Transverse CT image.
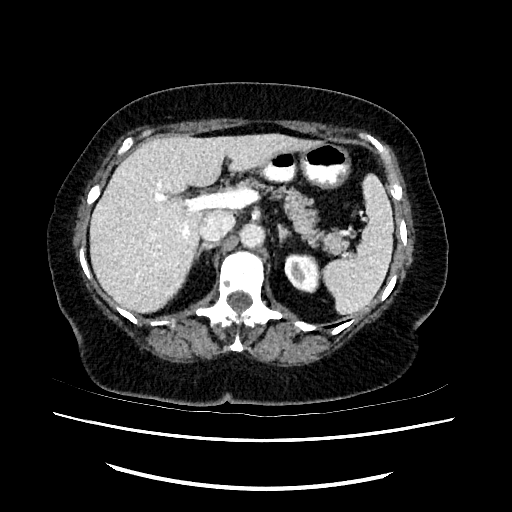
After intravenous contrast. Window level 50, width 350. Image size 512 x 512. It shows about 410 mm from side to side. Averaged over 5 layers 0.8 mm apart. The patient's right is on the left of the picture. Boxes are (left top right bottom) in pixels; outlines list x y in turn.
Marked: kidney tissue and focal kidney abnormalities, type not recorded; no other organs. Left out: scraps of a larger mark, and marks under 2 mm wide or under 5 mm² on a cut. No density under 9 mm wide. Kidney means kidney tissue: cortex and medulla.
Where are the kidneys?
The right kidney is not seen on this cut. Left kidney (282 253 321 293), at the level of its upper pole.
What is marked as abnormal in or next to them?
The left kidney shows no marked focal abnormality here.